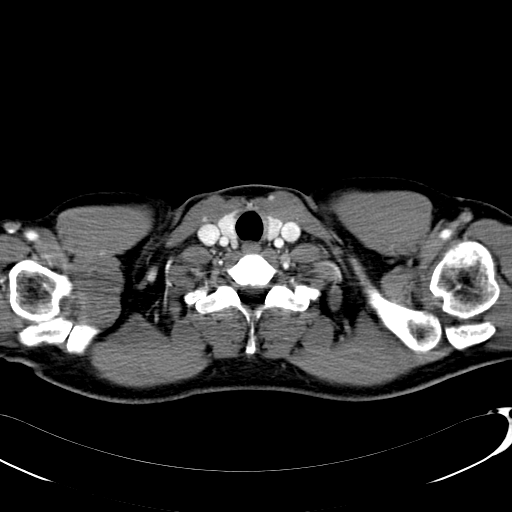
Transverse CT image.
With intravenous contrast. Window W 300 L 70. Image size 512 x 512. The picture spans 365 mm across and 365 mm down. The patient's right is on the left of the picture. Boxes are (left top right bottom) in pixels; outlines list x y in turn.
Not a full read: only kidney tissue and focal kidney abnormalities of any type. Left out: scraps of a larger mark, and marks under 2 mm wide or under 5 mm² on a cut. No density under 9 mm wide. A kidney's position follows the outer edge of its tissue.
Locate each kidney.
The slice lies above the level of the kidneys, by roughly 30 cm; no kidney tissue is cut.
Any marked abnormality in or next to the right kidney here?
No.
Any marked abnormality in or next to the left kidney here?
No.